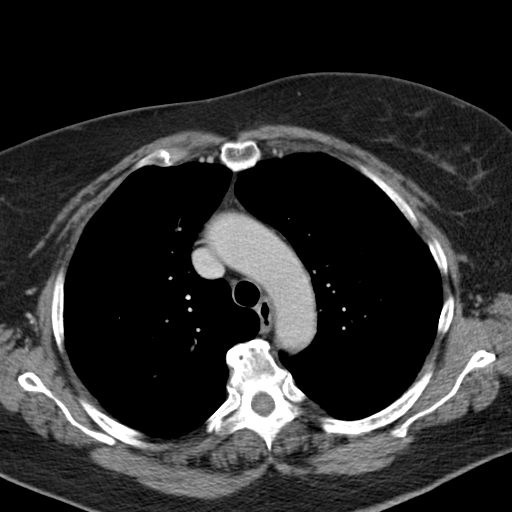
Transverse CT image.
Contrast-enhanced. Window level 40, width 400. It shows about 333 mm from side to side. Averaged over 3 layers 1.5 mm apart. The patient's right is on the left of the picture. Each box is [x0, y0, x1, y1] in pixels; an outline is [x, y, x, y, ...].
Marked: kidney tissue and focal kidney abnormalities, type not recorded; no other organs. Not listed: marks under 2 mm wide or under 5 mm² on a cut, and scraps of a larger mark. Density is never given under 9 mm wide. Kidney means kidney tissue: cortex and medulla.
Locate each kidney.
The slice lies above the level of the kidneys, by roughly 18 cm; no kidney tissue is cut.
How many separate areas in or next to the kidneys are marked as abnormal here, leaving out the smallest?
None.